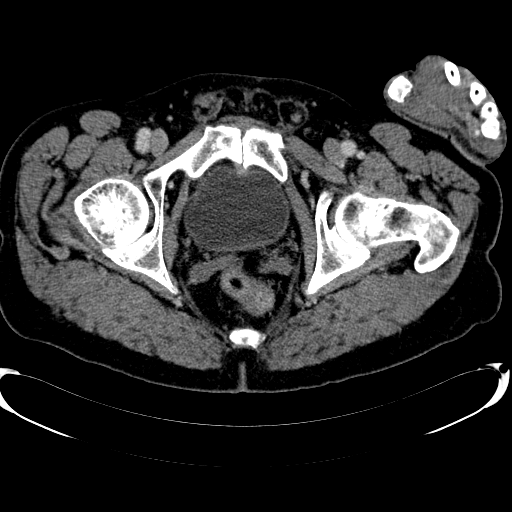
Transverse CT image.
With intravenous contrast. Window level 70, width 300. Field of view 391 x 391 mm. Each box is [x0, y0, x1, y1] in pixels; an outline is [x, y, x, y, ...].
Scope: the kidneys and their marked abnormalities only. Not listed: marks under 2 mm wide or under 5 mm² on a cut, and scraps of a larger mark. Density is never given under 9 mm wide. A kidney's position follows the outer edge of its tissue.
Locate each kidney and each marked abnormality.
The slice lies below the level of the kidneys, by about 18 cm; no kidney tissue is cut.